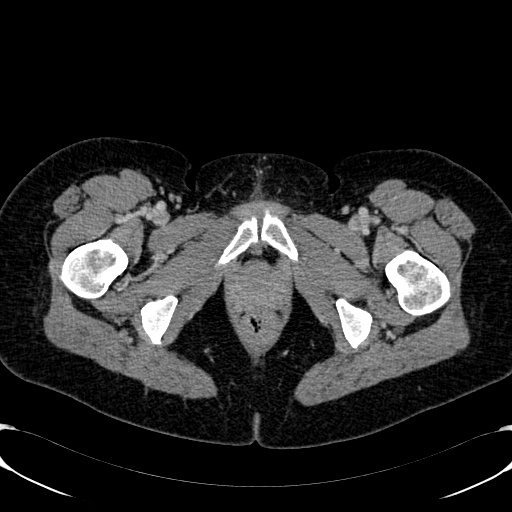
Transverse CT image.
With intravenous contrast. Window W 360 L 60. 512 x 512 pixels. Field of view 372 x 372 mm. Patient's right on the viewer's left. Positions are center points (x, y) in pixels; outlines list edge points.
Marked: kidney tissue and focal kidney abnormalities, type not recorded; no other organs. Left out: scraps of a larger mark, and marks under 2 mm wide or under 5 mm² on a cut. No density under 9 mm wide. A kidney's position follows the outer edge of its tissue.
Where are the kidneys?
This slice is about 19 cm below the level of the kidneys and shows no kidney.
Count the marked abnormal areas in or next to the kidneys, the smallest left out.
None.